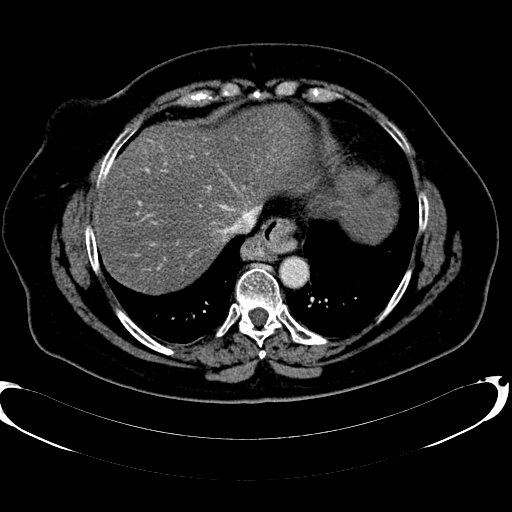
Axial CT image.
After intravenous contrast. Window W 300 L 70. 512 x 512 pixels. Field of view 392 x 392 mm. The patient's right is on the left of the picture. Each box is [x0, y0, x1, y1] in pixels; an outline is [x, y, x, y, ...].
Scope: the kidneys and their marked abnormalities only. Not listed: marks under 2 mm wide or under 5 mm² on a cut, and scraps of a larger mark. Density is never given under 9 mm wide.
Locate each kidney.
This slice is roughly 6 cm above the level of the kidneys and shows no kidney.
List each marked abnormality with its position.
None.